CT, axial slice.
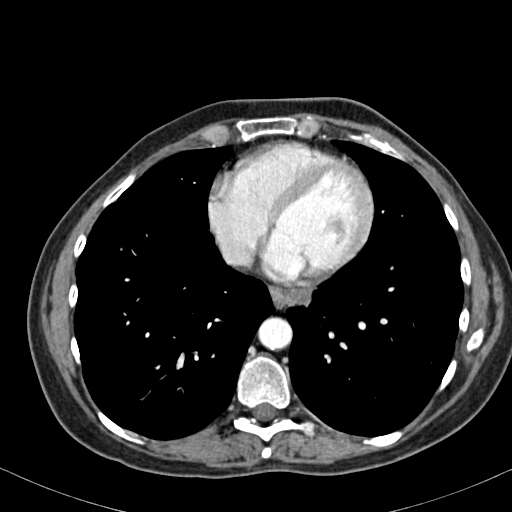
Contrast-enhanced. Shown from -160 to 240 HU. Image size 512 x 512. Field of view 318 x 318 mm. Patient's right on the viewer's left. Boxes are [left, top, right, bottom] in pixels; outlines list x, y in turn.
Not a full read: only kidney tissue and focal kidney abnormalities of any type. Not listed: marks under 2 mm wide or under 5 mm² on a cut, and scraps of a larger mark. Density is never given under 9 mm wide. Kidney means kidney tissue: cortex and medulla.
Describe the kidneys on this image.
The slice lies above the level of the kidneys, by about 8 cm; no kidney tissue is cut.